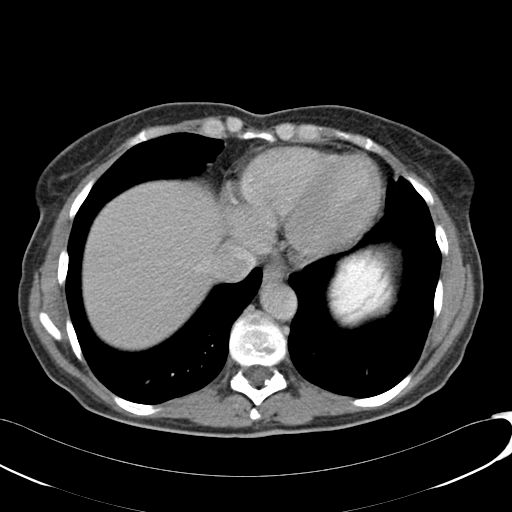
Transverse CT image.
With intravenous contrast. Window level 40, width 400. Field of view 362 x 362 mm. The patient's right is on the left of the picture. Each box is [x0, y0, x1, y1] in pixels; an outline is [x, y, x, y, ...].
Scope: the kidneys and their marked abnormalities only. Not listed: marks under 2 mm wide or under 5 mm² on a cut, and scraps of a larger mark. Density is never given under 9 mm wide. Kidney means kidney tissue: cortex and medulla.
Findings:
No kidney is on this slice, which lies roughly 3 cm above the level of the kidneys.